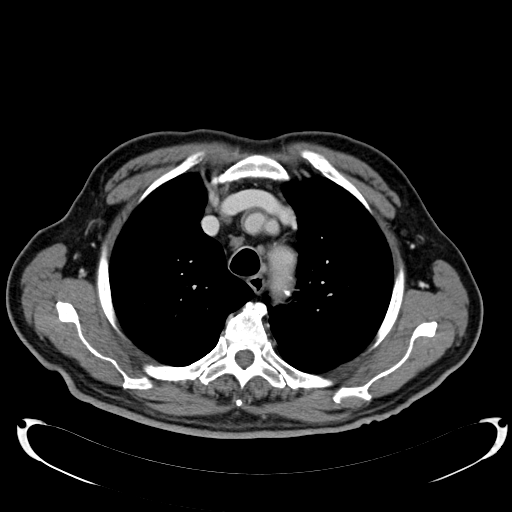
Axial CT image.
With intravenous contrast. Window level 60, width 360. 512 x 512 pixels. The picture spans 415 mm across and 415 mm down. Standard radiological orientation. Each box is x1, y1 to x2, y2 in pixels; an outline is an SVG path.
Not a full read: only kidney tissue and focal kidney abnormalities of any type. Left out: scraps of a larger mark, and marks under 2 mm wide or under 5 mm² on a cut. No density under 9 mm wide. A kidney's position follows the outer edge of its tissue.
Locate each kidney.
This slice is about 25 cm above the level of the kidneys and shows no kidney.
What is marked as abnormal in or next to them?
None.